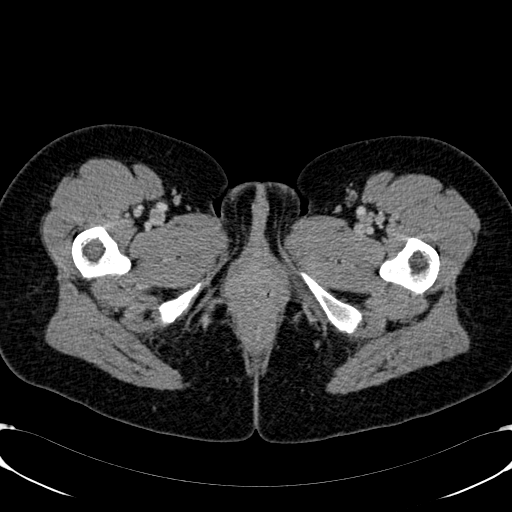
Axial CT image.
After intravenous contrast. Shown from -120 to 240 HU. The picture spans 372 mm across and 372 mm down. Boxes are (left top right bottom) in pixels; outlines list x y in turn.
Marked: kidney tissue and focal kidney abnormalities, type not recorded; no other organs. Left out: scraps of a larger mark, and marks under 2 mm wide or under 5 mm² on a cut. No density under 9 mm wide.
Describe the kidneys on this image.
The slice lies below the level of the kidneys, by roughly 21 cm; no kidney tissue is cut.